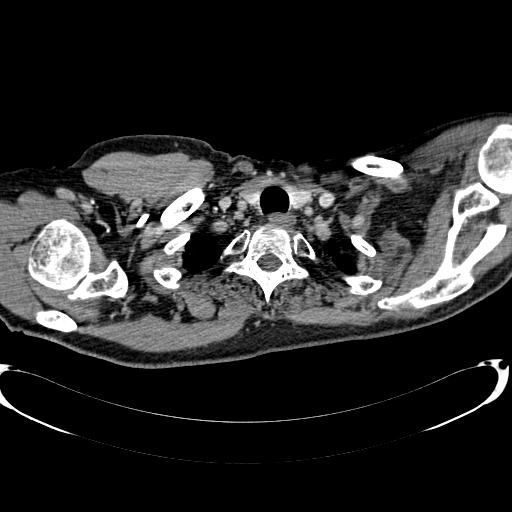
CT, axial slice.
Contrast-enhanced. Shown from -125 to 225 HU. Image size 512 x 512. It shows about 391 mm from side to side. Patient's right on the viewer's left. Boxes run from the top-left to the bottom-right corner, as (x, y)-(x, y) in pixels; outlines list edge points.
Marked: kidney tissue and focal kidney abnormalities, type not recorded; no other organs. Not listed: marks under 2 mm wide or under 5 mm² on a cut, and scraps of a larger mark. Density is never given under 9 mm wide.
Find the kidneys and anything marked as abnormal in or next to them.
The slice lies above the level of the kidneys, by about 29 cm; no kidney tissue is cut.